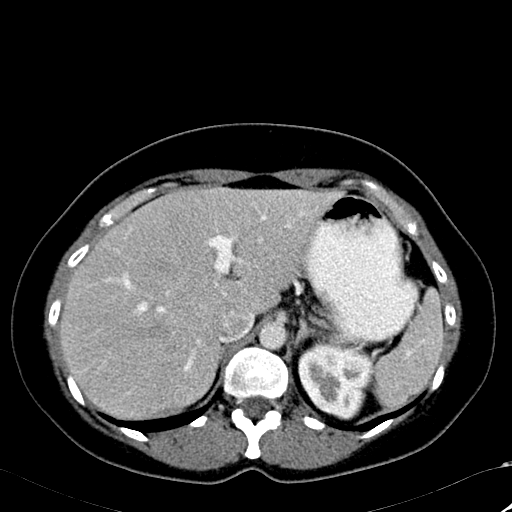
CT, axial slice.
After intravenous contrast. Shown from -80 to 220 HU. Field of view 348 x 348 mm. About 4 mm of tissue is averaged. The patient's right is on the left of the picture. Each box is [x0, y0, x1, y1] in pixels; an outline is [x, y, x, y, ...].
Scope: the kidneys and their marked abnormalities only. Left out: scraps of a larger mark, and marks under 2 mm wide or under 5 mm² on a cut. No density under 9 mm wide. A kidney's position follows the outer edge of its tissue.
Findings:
The right kidney is not seen on this cut. Left kidney [297, 345, 372, 420]; the slice crosses its upper pole.
No lesion is recorded in the left kidney on this cut.